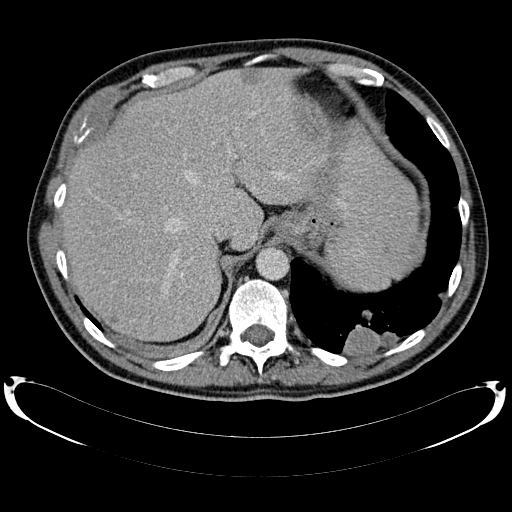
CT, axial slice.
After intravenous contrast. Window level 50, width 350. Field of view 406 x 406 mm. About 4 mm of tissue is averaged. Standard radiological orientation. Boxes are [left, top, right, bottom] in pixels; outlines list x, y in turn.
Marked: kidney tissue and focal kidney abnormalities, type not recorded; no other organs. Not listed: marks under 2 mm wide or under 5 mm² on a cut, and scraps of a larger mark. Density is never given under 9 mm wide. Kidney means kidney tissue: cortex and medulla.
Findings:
This slice is roughly 3 cm above the level of the kidneys and shows no kidney.